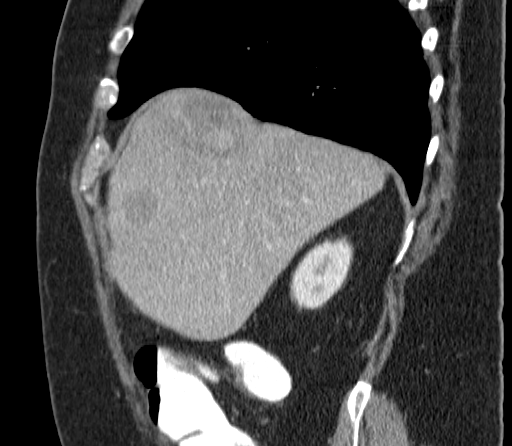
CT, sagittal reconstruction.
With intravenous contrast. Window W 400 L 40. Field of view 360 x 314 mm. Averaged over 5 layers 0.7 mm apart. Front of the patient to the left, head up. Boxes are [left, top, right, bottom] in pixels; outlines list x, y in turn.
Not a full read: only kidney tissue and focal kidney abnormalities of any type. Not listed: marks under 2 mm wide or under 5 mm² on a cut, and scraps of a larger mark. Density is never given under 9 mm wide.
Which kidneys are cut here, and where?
Right kidney tissue: outline [339, 239, 345, 239, 351, 246, 353, 251, 346, 279, 337, 292, 322, 306, 313, 310, 300, 307, 292, 298, 292, 279, 296, 268, 310, 250, 321, 243, 335, 242].
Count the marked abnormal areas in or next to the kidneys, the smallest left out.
None.
The right kidney shows no marked focal abnormality here.